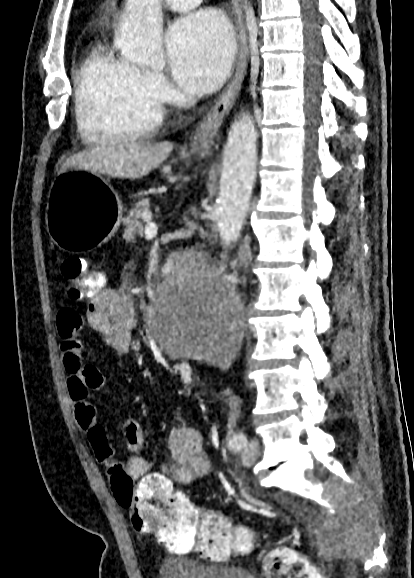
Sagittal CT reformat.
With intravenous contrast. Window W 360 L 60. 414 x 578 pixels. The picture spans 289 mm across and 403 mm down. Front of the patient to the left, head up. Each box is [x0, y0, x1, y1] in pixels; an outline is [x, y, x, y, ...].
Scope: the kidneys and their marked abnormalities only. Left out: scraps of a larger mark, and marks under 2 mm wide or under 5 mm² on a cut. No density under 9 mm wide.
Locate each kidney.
No left kidney tissue is outlined on this cut, only the focal abnormality.
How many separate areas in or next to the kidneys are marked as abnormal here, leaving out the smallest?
One.
- Focal abnormality of the left kidney, 9.7 x 6.8 cm, outline [180, 250, 199, 250, 208, 253, 217, 264, 222, 266, 221, 269, 223, 271, 221, 274, 243, 302, 240, 307, 244, 309, 240, 314, 245, 318, 238, 320, 243, 323, 243, 327, 238, 330, 240, 341, 232, 353, 232, 358, 227, 363, 229, 366, 225, 370, 201, 360, 185, 358, 181, 356, 171, 356, 166, 350, 154, 341, 152, 325, 148, 315, 148, 308, 151, 296, 150, 291, 155, 290, 157, 288, 154, 285, 149, 285, 149, 268, 147, 254, 149, 252, 154, 252, 159, 261, 164, 265, 167, 262, 167, 258, 171, 253]; mean about 60 HU.